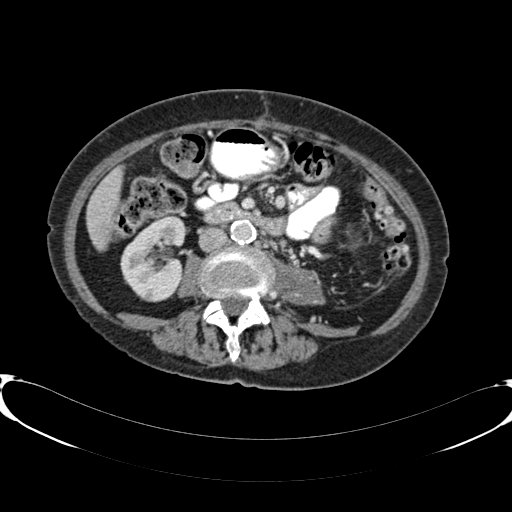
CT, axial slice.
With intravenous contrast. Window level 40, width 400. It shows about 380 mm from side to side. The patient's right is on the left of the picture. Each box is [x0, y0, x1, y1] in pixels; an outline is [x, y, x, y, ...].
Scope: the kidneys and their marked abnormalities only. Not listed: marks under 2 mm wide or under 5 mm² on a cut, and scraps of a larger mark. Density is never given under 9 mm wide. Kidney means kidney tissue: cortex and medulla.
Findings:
Right kidney tissue: [118, 215, 187, 304], cut through its interpolar region. The left kidney is absent.
| Finding and side | Description | Size on this cut | Attenuation | Position |
|---|---|---|---|---|
| abnormality, right kidney | only its edge is cut here | - | - | [142, 293, 152, 303] |